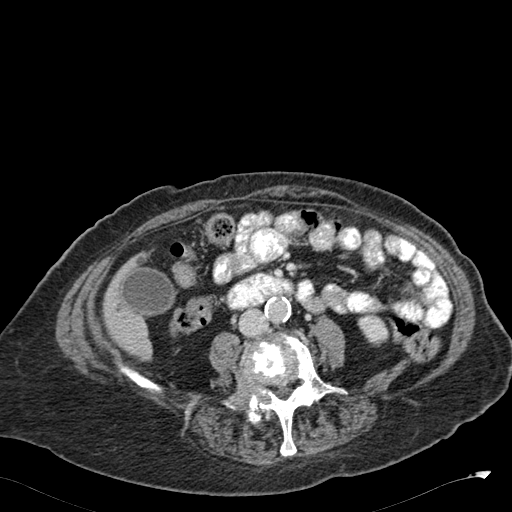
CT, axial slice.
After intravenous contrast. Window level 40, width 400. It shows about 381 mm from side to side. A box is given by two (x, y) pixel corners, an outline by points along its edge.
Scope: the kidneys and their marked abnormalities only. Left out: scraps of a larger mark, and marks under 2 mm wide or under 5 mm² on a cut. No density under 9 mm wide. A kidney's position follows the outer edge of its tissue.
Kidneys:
The right kidney is not seen on this cut. Left kidney tissue: (356, 313)-(390, 347); the slice crosses its lower pole.
No focal abnormality is marked in the left kidney on this image.